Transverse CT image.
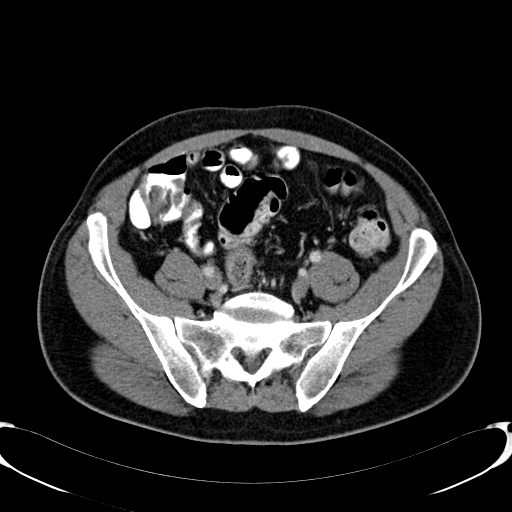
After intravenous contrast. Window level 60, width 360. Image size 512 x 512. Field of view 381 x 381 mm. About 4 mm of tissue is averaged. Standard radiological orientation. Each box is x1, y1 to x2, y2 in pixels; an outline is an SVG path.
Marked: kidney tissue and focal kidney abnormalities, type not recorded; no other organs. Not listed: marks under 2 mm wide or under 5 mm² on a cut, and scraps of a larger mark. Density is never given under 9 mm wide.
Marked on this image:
No kidney is on this slice, which lies about 10 cm below the level of the kidneys.